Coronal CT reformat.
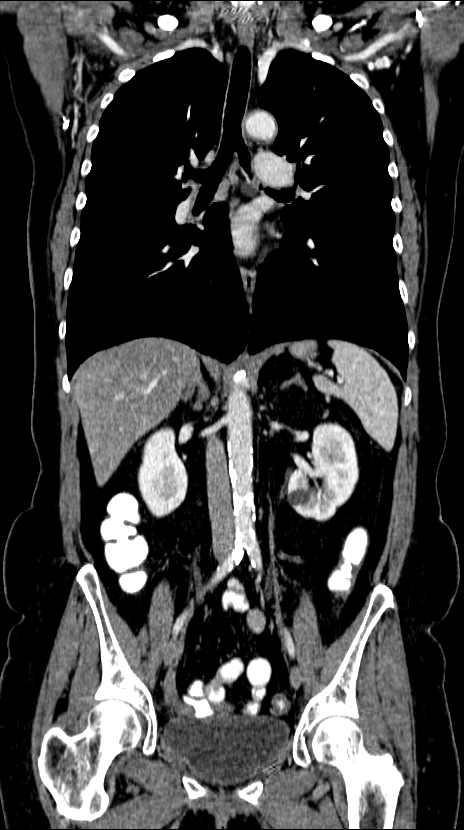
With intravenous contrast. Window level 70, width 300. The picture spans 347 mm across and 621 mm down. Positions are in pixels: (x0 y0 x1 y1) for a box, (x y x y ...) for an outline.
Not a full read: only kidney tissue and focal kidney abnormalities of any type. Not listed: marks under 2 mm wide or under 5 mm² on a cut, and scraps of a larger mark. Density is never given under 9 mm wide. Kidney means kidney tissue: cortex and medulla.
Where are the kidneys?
Right kidney tissue: outline (162 427 169 427 176 432 174 446 178 456 186 469 188 483 186 495 179 507 169 515 166 515 164 517 156 517 149 506 144 501 142 492 139 489 139 468 142 464 143 452 145 450 145 445 148 442 149 436 158 431). Left kidney tissue: outline (321 423 339 423 348 431 353 437 358 457 357 484 351 498 337 511 333 517 326 521 305 519 301 517 293 506 305 505 310 500 312 497 306 491 305 488 300 487 288 493 288 483 292 474 297 469 305 470 308 484 311 489 316 491 318 489 321 489 324 484 324 479 322 477 315 477 313 475 309 477 309 470 313 468 313 457 311 446 313 442 313 435 317 425).
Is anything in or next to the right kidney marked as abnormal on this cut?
No. The right kidney shows no marked abnormality here.
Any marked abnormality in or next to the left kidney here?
Yes. The left kidney has an abnormality of 19 x 14 mm, medial lower pole, at (286 486 313 506); about 15 HU inside, lower than the kidney tissue beside it (about 135 HU).